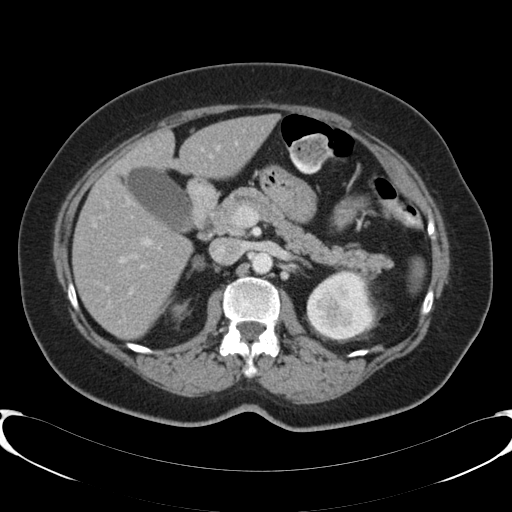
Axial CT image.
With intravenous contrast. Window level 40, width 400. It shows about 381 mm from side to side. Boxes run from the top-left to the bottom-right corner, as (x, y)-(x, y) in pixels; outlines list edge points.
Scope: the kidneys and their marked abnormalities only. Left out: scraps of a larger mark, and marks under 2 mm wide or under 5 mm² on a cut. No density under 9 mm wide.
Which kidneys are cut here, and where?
The right renal parenchyma is at (171, 300)-(190, 319). Left kidney (305, 271)-(376, 343), cut through its upper pole.
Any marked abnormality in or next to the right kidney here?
No. No focal abnormality is marked in the right kidney on this image.
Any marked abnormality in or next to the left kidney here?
No. No focal abnormality is marked in the left kidney on this image.